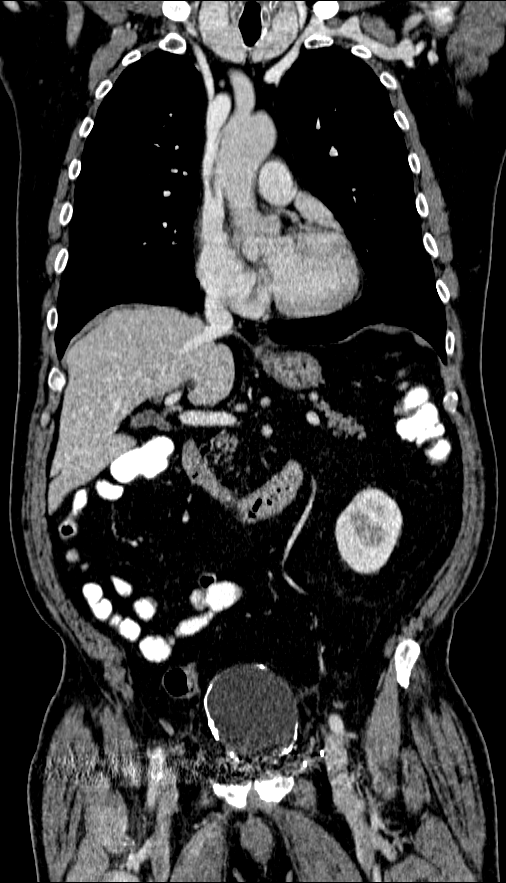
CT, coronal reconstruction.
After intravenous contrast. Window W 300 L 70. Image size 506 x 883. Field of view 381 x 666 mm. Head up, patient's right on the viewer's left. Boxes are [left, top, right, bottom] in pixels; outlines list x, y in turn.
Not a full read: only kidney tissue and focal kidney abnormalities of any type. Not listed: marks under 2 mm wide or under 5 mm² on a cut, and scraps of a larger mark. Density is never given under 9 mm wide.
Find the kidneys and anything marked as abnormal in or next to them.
No right kidney on this image. The left renal parenchyma is at [334, 487, 403, 577].
The left kidney shows no marked lesion here.